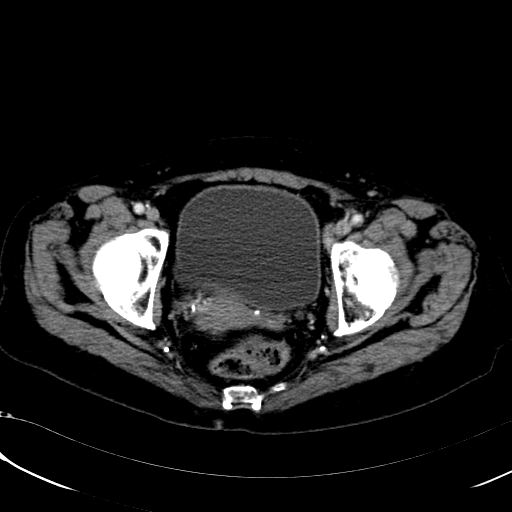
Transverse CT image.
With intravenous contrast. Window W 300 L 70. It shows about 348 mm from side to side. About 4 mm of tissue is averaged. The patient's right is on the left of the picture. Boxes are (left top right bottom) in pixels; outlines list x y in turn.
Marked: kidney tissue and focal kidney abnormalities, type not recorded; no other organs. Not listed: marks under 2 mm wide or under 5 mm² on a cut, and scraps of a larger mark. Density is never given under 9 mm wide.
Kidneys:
No kidney is on this slice, which lies roughly 14 cm below the level of the kidneys.